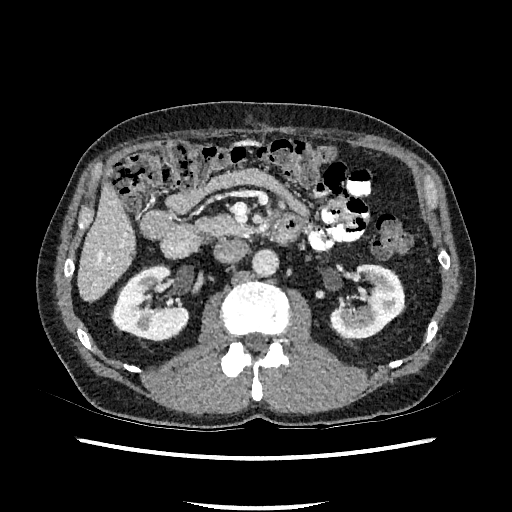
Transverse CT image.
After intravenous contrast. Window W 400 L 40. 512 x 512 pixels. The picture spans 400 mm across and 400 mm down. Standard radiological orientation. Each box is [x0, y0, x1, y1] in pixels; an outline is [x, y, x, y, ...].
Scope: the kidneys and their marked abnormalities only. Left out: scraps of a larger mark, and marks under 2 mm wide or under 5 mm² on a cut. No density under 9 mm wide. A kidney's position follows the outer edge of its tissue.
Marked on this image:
Right kidney tissue: outline [157, 266, 164, 266, 165, 268, 168, 268, 170, 270, 169, 276, 166, 276, 160, 283, 156, 283, 147, 290, 143, 295, 145, 298, 140, 304, 140, 309, 160, 311, 171, 310, 174, 307, 184, 307, 187, 310, 188, 319, 183, 329, 178, 334, 174, 335, 169, 339, 143, 339, 135, 334, 125, 332, 124, 330, 119, 329, 114, 323, 113, 312, 116, 302, 118, 301, 119, 294, 129, 280, 137, 274, 141, 273, 142, 271, 151, 268, 156, 268], at the level of its middle third. Left kidney tissue: outline [360, 265, 379, 265, 393, 271, 398, 276, 399, 281, 402, 284, 403, 292, 405, 294, 405, 303, 403, 310, 394, 319, 391, 320, 380, 332, 366, 338, 344, 338, 333, 328, 332, 324, 330, 323, 330, 316, 332, 315, 332, 312, 335, 309, 356, 310, 357, 308, 366, 306, 367, 300, 372, 295, 372, 289, 374, 288, 374, 286, 368, 280, 365, 279, 365, 276, 363, 274, 357, 273, 357, 266]; the slice crosses its middle third.
No lesion is recorded in either kidney on this cut.